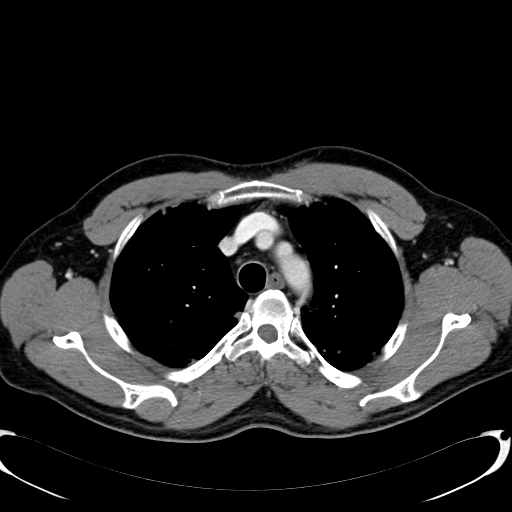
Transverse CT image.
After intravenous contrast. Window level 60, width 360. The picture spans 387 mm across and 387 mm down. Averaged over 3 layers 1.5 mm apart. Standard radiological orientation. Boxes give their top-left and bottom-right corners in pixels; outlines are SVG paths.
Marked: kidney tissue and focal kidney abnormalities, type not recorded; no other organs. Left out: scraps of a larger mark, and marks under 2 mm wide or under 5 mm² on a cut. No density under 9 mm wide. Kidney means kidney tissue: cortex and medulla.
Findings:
No kidney is on this slice, which lies about 19 cm above the level of the kidney.